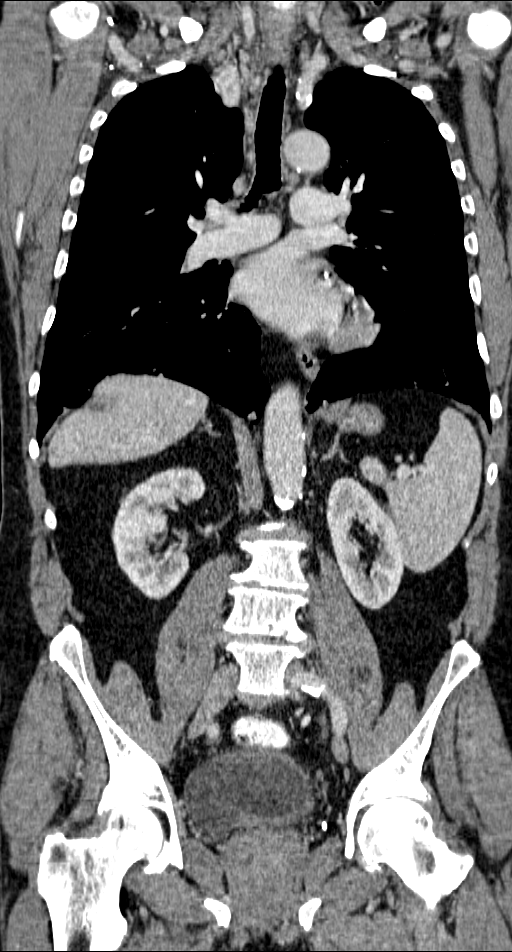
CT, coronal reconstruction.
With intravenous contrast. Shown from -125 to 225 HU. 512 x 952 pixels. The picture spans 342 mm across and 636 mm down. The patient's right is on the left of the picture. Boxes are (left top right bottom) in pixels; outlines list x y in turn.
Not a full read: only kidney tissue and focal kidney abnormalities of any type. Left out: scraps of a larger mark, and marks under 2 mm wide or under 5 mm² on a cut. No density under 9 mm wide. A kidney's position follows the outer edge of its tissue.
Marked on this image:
Right kidney tissue: outline (167 469 195 469 201 475 204 481 204 491 202 493 201 498 197 501 187 501 182 496 177 496 172 502 171 507 165 511 166 528 163 532 159 532 150 543 149 547 151 553 163 566 166 564 165 560 175 551 184 553 189 560 186 574 178 586 175 588 175 590 160 600 153 600 140 591 130 581 127 574 121 568 118 563 117 552 115 550 115 544 112 536 115 519 117 517 120 505 124 500 124 497 134 487 137 487 154 474 160 474). Left kidney tissue: outline (339 478 354 478 358 483 361 483 362 486 369 492 375 502 384 510 389 517 394 526 401 548 403 557 403 576 398 590 394 597 385 606 376 611 364 606 352 594 352 592 344 581 343 574 340 570 333 550 327 519 327 508 331 487).
No focal lesion is recorded in either kidney on this cut.